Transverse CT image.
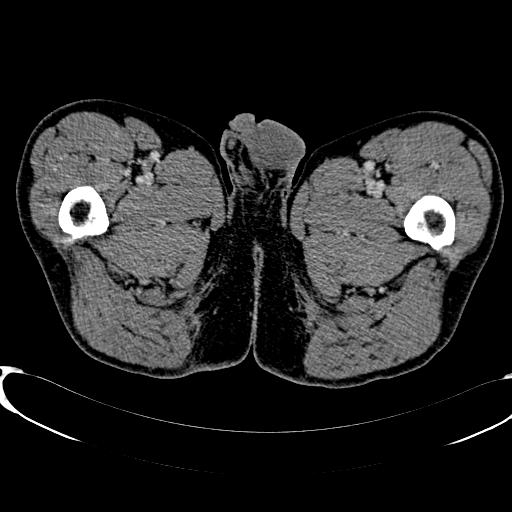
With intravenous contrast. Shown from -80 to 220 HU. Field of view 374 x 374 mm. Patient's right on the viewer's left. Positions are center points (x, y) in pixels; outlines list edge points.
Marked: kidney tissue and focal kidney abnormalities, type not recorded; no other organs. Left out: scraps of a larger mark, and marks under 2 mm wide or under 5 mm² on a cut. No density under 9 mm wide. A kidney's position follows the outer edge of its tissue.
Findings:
The slice lies below the level of the kidneys, by about 28 cm; no kidney tissue is cut.